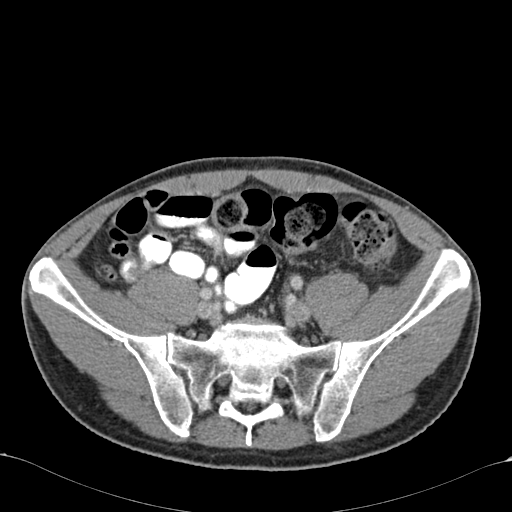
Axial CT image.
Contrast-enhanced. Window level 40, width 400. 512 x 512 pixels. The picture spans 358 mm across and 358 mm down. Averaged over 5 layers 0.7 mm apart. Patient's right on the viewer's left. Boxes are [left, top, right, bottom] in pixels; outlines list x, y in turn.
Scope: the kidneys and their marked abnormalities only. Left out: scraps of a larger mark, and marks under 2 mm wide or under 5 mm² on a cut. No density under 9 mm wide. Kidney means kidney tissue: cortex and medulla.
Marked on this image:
This slice is roughly 7 cm below the level of the kidney and shows no kidney.